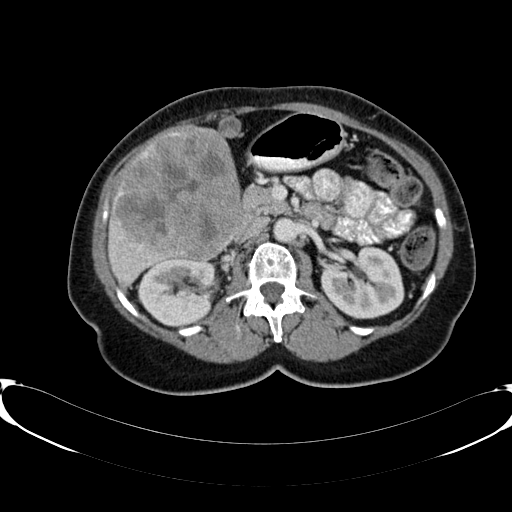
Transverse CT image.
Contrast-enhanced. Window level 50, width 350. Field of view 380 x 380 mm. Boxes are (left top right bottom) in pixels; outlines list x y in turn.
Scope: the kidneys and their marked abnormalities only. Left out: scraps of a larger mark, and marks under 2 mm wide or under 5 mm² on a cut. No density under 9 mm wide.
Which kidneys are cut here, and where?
Right kidney tissue: outline (197 259 210 263 218 271 218 283 209 293 212 305 204 318 192 324 184 326 172 326 164 324 153 317 143 307 139 299 140 283 145 275 152 268 164 261), cut through its interpolar region. Left kidney tissue: outline (368 247 383 249 385 252 391 255 392 258 396 261 397 266 399 267 400 274 402 275 404 298 400 306 393 310 391 313 381 315 380 317 376 318 354 318 351 315 345 314 343 311 338 309 327 298 322 288 321 276 323 269 326 267 337 267 341 268 348 274 349 281 351 283 371 284 372 283 369 282 368 277 364 274 358 261 358 253 361 249); the slice crosses its interpolar region.
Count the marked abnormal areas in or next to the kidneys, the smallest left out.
None.
No focal abnormality is marked in either kidney on this image.